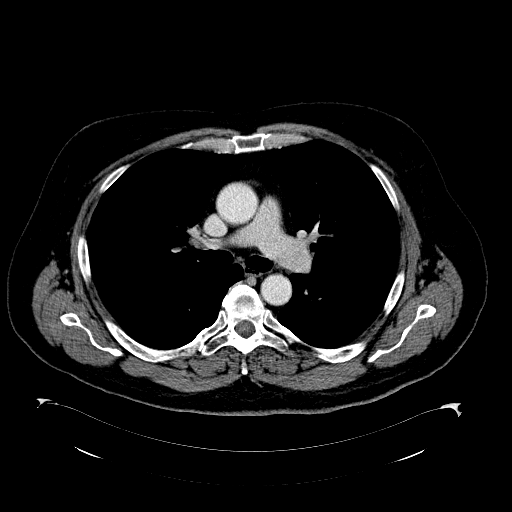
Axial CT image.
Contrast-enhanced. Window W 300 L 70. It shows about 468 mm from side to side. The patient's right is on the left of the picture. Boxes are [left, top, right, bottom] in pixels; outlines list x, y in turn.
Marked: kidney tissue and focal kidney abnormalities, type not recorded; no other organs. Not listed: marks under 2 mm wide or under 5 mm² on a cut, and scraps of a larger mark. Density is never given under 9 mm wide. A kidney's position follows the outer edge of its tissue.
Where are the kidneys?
This slice is about 16 cm above the level of the kidneys and shows no kidney.
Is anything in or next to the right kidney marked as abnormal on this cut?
No.
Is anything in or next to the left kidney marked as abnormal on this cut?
No.